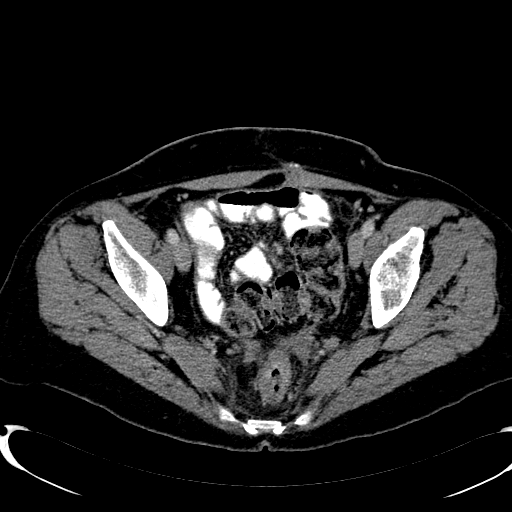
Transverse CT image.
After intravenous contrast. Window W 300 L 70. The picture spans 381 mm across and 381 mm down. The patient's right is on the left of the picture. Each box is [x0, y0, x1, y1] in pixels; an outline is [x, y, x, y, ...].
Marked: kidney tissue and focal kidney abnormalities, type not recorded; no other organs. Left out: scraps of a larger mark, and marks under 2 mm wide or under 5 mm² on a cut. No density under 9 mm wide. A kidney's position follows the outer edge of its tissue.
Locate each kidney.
No kidney is on this slice, which lies about 12 cm below the level of the kidneys.
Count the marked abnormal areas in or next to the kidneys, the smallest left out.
None.